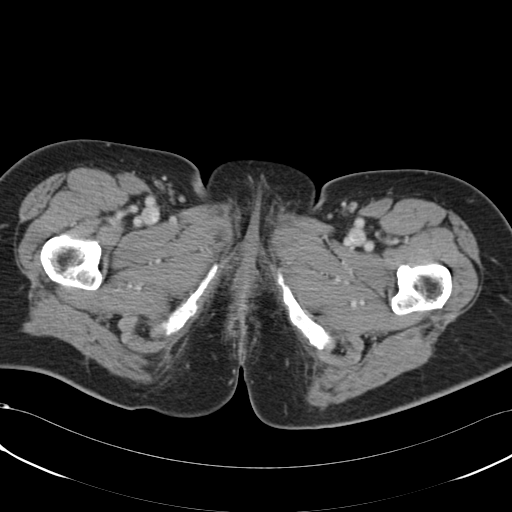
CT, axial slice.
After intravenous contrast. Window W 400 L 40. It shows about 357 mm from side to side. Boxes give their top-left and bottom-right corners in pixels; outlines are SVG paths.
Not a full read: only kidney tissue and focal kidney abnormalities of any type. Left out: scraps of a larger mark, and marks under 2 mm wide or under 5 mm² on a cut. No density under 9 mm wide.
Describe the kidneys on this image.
The slice lies below the level of the kidneys, by roughly 18 cm; no kidney tissue is cut.